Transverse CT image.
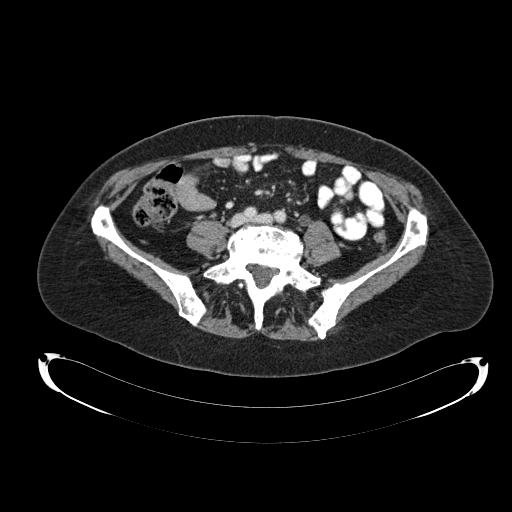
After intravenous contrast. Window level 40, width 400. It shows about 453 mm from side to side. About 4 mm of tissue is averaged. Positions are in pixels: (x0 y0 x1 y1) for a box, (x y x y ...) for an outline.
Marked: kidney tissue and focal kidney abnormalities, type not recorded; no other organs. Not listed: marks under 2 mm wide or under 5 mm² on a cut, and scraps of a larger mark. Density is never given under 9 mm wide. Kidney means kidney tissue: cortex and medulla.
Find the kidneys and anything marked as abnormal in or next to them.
No kidney is on this slice, which lies roughly 3 cm below the level of the kidneys.